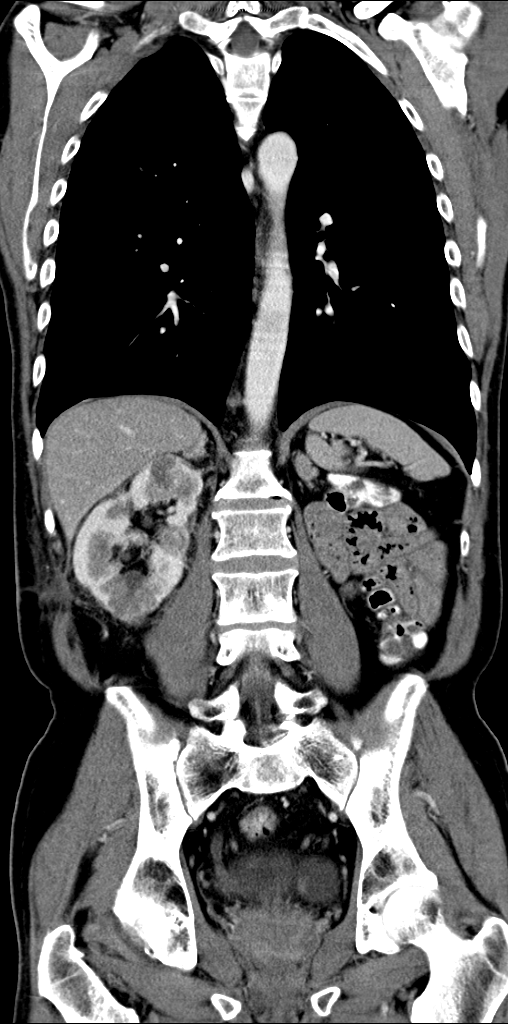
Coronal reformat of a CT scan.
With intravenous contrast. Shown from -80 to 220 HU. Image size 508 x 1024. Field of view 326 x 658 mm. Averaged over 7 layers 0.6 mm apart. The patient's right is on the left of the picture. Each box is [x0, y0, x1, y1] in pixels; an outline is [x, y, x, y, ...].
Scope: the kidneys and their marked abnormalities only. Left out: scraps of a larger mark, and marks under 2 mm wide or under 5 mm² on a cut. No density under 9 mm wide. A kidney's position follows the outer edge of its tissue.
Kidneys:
Right kidney tissue: in two parts, outline [173, 458, 179, 458, 187, 463, 198, 473, 203, 480, 203, 488, 199, 497, 199, 505, 188, 520, 190, 536, 186, 537, 178, 527, 165, 524, 165, 520, 173, 515, 175, 512, 174, 500, 170, 500, 167, 503, 151, 503, 146, 506, 146, 509, 144, 511, 132, 517, 128, 523, 125, 537, 123, 541, 117, 546, 114, 556, 119, 569, 123, 576, 115, 577, 112, 581, 107, 583, 102, 588, 110, 595, 110, 606, 107, 607, 99, 601, 77, 578, 76, 573, 73, 569, 73, 550, 79, 532, 83, 528, 88, 517, 104, 499, 119, 496, 128, 491, 136, 475, 142, 471, 149, 463, 153, 463, 151, 468, 152, 474, 154, 476, 153, 478, 155, 482, 158, 485, 167, 486, 171, 483, 172, 482, 166, 472, 176, 463] and outline [157, 545, 161, 545, 164, 550, 168, 553, 175, 555, 185, 555, 185, 562, 181, 576, 176, 582, 172, 591, 158, 603, 155, 596, 159, 589, 165, 583, 163, 582, 162, 583, 153, 581, 145, 581, 141, 583, 131, 583, 128, 582, 125, 577, 145, 576, 149, 574, 151, 572, 150, 556]. There is no left kidney.
| Finding and side | Description | Size on this cut | Attenuation | Position |
|---|---|---|---|---|
| abnormality, right kidney | - | 40 by 30 mm | average density 65 HU, darker than the nearby kidney tissue (about 130 HU) | [101, 575, 166, 622] |
| abnormality, right kidney | upper pole | 20 by 17 mm | about 40 HU inside, lower than the kidney tissue beside it (about 100 HU) | [150, 456, 177, 487] |
| abnormality, right kidney | medial mid portion | 24 by 17 mm | about 85 HU inside, lower than the kidney tissue beside it (about 150 HU) | [156, 524, 191, 556] |